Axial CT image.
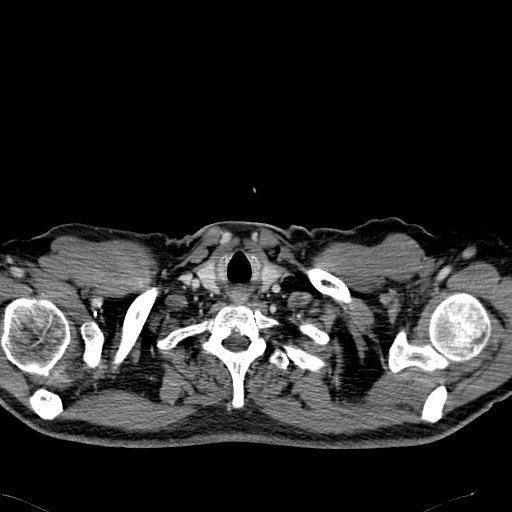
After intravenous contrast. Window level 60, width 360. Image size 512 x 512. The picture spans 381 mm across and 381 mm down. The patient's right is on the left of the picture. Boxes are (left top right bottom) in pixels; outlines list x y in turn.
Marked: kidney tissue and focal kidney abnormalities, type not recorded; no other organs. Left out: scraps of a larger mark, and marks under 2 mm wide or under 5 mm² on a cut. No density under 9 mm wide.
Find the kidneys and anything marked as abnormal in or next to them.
This slice is about 26 cm above the level of the kidneys and shows no kidney.